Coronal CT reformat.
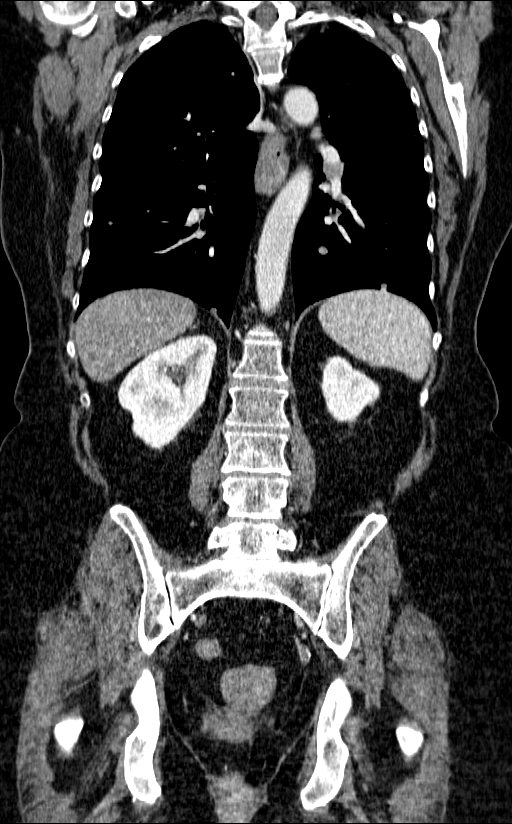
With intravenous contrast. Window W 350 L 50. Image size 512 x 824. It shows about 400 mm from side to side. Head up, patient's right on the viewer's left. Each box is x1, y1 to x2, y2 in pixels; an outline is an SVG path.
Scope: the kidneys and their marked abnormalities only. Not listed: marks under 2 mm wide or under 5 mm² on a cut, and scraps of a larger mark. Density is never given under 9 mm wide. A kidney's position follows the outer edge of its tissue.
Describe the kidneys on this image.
Right kidney tissue: x1=116 y1=334 x2=219 y2=451. Left kidney tissue: x1=319 y1=354 x2=382 y2=424.
No abnormality is recorded in either kidney on this cut.